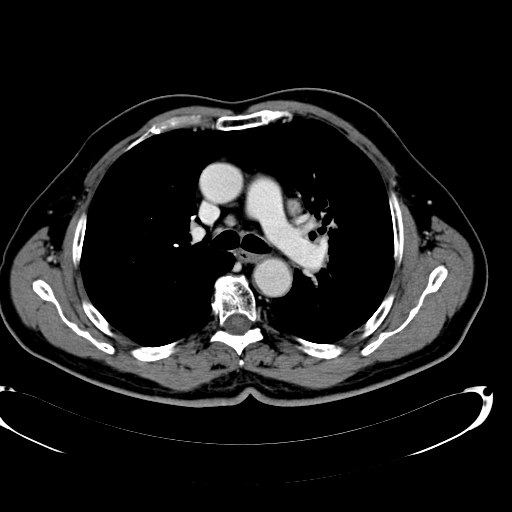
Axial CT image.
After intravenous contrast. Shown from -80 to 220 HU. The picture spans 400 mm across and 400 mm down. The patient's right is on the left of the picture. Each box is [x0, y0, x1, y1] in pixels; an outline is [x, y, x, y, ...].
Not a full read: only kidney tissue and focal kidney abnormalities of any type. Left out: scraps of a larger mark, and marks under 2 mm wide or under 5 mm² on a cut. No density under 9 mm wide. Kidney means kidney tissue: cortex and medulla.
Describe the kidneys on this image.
No kidney is on this slice, which lies about 19 cm above the level of the kidney.